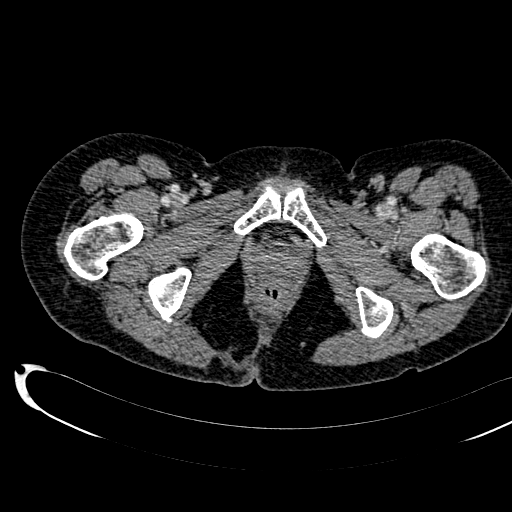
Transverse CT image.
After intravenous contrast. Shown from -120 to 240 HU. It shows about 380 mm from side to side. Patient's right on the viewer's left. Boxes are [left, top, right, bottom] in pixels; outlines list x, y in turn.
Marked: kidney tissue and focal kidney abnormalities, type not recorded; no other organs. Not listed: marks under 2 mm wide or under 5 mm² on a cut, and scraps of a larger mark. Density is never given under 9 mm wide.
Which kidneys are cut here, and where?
The slice lies below the level of the kidneys, by about 24 cm; no kidney tissue is cut.
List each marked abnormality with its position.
None.